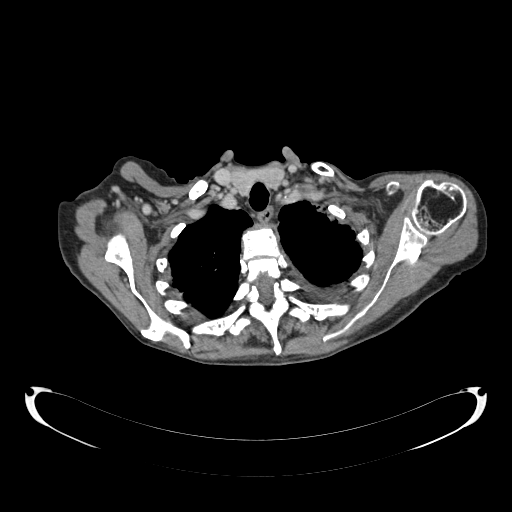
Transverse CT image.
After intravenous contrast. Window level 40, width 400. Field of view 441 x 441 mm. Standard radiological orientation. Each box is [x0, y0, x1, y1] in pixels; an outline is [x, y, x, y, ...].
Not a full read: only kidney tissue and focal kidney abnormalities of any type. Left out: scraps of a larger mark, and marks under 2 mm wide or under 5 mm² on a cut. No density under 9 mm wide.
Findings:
No kidney is on this slice, which lies about 20 cm above the level of the kidneys.